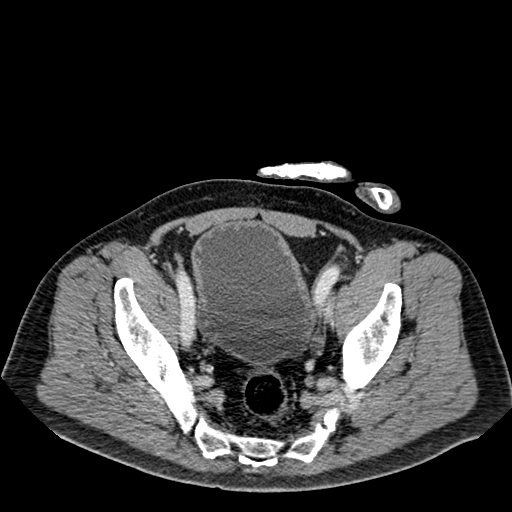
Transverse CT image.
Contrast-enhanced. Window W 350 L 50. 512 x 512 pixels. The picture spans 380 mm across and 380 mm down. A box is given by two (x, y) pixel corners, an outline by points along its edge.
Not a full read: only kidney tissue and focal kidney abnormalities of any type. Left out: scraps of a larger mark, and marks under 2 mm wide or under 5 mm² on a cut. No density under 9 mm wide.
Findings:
No kidney is on this slice, which lies roughly 11 cm below the level of the kidney.